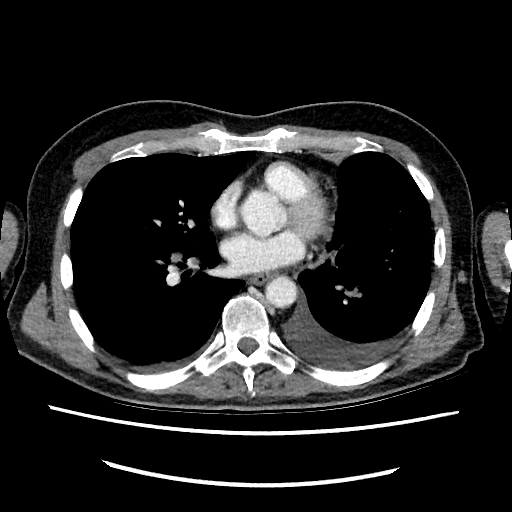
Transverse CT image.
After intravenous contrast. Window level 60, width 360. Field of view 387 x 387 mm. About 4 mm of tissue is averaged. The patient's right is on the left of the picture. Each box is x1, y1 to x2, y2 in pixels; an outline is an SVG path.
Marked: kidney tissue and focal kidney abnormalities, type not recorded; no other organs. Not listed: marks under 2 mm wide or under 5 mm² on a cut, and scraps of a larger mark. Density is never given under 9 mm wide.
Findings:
No kidney is on this slice, which lies about 12 cm above the level of the kidney.